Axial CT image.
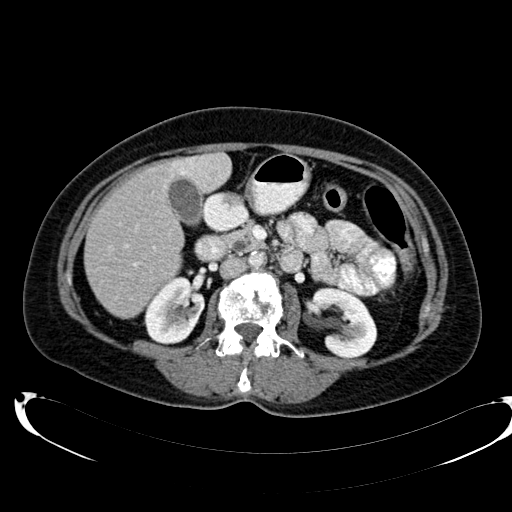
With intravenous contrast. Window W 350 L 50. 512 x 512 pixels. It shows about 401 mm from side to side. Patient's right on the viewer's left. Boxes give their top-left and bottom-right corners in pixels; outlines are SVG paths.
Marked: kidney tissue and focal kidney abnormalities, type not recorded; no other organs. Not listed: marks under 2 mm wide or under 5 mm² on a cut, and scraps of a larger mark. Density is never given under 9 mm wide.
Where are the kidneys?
Right kidney x1=144 y1=276 x2=207 y2=346. Left kidney tissue: x1=311 y1=286 x2=379 y2=359; the slice crosses its mid portion.
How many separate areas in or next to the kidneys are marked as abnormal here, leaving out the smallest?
None.
No focal lesion is recorded in either kidney on this cut.